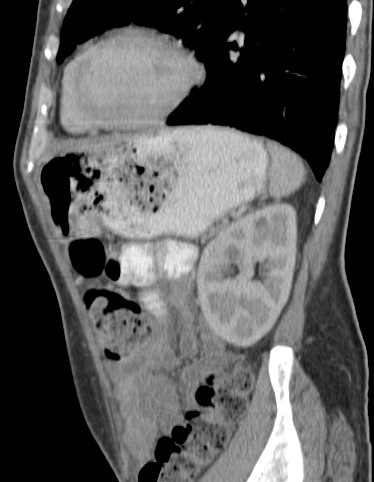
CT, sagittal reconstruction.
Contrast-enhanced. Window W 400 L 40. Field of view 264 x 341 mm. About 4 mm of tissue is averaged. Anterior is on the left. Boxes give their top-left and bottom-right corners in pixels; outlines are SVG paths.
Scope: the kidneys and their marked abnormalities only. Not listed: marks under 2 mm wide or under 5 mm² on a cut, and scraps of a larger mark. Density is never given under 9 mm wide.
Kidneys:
The left renal parenchyma is at x1=195 y1=202 x2=299 y2=348.
- Focal lesion of the left kidney, 9 by 7 mm, at x1=254 y1=217 x2=268 y2=230.